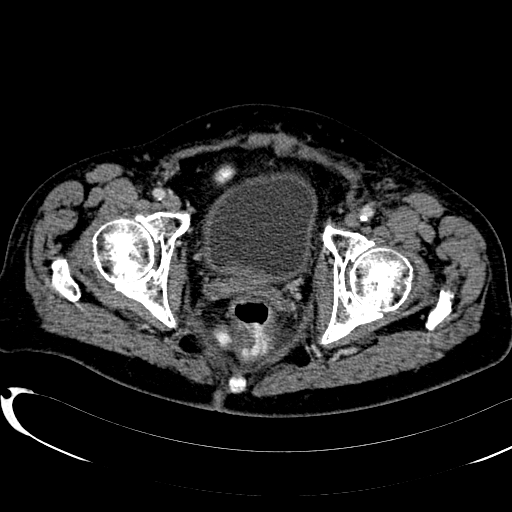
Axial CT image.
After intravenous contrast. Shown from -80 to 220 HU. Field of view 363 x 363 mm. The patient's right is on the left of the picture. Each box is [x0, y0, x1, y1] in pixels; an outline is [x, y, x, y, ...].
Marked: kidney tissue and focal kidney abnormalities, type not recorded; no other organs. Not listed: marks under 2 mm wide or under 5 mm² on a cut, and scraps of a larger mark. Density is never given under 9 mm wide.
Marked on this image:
This slice is about 12 cm below the level of the kidneys and shows no kidney.